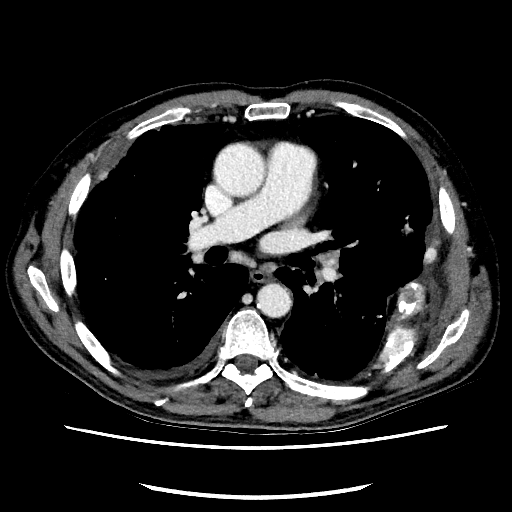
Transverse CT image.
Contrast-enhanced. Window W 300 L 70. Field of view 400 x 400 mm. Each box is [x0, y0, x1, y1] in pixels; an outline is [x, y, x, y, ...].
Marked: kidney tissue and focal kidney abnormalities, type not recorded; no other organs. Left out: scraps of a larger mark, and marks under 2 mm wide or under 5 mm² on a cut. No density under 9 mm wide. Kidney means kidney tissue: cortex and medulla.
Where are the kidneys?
This slice is about 12 cm above the level of the kidneys and shows no kidney.
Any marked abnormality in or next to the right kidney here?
No.
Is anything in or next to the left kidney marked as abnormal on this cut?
No.